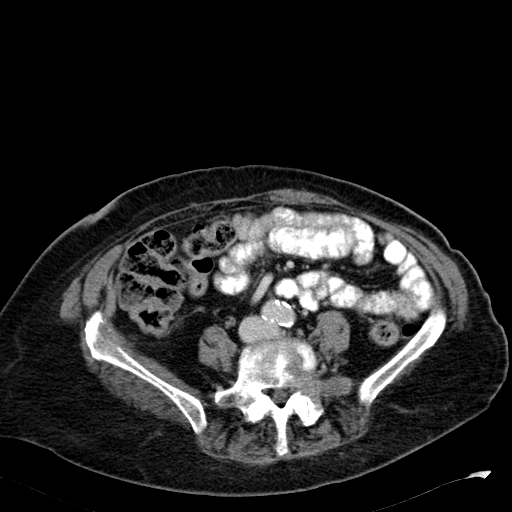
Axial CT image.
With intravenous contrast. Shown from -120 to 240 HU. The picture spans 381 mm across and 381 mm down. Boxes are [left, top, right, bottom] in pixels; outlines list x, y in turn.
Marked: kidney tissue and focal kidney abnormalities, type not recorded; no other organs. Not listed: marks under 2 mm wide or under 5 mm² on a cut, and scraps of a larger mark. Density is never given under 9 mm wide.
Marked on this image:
This slice is less than 3 cm below the level of the kidneys and shows no kidney.